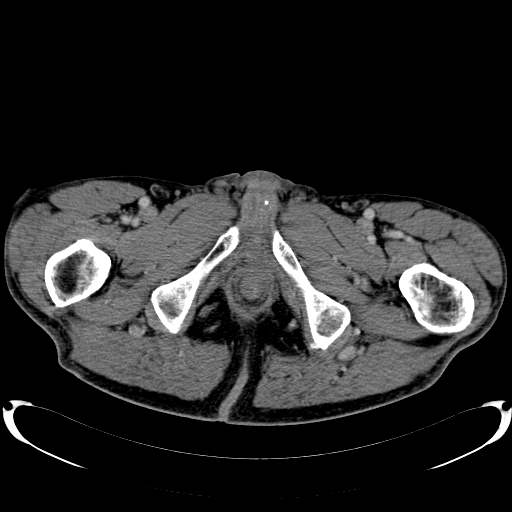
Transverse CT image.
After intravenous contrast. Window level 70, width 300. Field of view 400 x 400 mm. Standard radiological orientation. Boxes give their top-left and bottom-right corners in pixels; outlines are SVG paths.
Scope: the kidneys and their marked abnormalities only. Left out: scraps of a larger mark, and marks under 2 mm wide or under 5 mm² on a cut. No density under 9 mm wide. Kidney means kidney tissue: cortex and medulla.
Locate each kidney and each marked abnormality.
The slice lies below the level of the kidneys, by roughly 20 cm; no kidney tissue is cut.